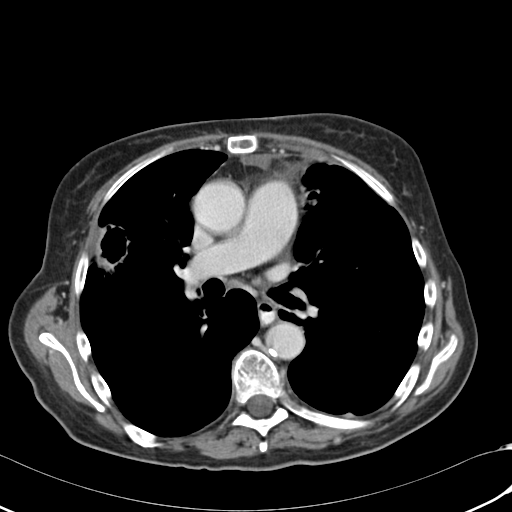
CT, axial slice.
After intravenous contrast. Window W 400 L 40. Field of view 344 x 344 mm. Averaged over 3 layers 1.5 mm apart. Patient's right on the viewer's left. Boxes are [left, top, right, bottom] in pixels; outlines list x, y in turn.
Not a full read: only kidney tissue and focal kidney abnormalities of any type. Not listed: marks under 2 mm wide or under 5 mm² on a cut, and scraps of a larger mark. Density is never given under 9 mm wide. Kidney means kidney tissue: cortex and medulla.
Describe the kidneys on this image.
No kidney is on this slice, which lies about 12 cm above the level of the kidneys.